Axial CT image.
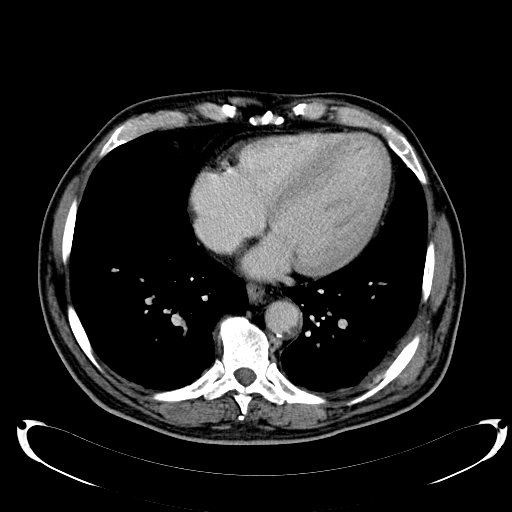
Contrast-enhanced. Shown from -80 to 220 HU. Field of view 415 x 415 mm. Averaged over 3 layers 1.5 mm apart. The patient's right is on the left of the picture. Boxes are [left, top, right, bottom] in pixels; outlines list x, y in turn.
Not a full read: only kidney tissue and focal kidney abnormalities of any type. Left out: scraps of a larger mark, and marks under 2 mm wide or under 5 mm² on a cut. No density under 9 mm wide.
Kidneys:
No kidney is on this slice, which lies about 11 cm above the level of the kidneys.